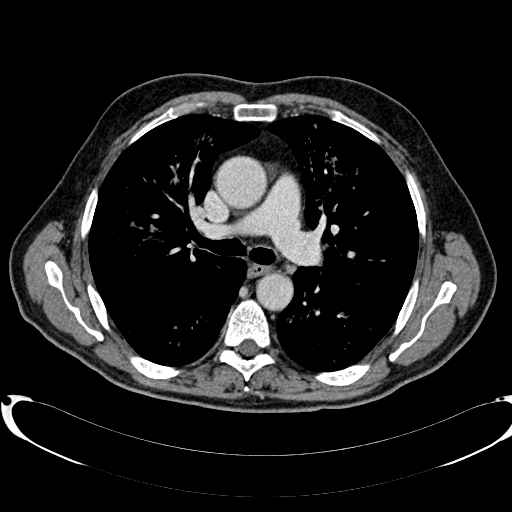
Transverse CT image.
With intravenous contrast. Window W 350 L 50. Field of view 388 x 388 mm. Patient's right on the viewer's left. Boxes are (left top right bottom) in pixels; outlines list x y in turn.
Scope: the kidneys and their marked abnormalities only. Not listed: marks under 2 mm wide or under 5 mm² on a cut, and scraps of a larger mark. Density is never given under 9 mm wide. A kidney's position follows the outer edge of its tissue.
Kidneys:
The slice lies above the level of the kidneys, by roughly 19 cm; no kidney tissue is cut.